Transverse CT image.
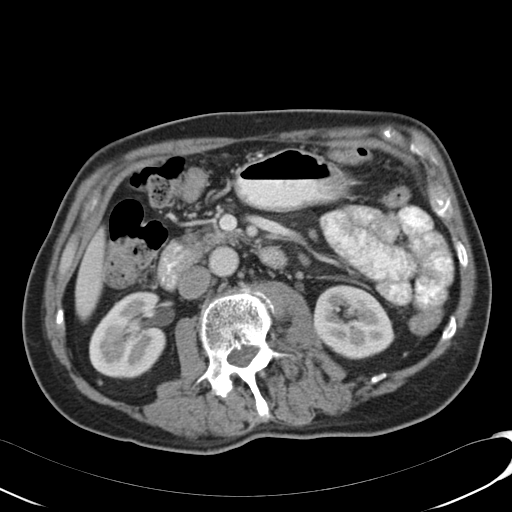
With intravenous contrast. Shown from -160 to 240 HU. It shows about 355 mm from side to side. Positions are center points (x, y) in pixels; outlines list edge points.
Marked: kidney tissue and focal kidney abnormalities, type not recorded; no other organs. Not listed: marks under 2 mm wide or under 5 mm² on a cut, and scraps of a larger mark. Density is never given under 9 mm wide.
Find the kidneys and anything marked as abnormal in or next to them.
Right kidney tissue: outline (137, 293) (155, 295) (158, 297) (158, 302) (153, 307) (139, 312) (132, 319) (125, 331) (124, 338) (128, 341) (138, 341) (144, 331) (150, 329) (158, 329) (162, 330) (165, 333) (165, 345) (155, 361) (144, 372) (133, 376) (116, 376) (107, 374) (99, 370) (92, 362) (92, 360) (90, 360) (91, 339) (94, 338) (96, 330) (117, 304) (128, 296), at the level of its mid portion. Left kidney tissue: outline (334, 286) (349, 286) (352, 288) (363, 290) (373, 296) (379, 302) (386, 314) (388, 321) (390, 321) (390, 325) (392, 326) (393, 339) (384, 348) (375, 353) (368, 354) (359, 358) (351, 358) (335, 350) (318, 333) (317, 334) (317, 330) (314, 324) (316, 301) (324, 292) (331, 288) (334, 288).
No focal abnormality is recorded in either kidney on this cut.